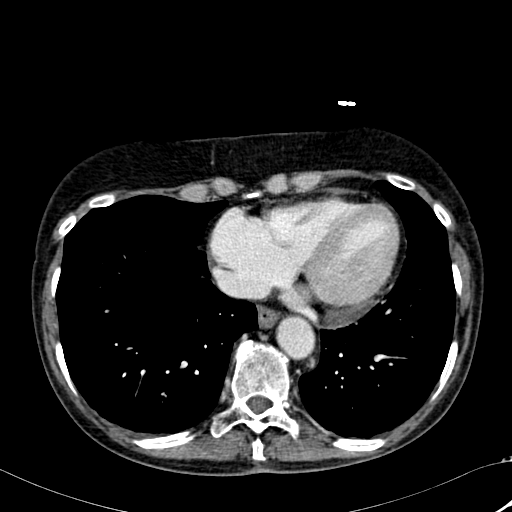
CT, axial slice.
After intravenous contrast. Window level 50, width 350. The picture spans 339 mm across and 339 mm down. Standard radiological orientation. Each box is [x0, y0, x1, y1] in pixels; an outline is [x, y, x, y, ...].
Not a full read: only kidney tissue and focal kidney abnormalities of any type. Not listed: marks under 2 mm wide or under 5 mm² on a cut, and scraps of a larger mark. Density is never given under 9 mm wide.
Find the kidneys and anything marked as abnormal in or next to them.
No kidney is on this slice, which lies about 6 cm above the level of the kidney.